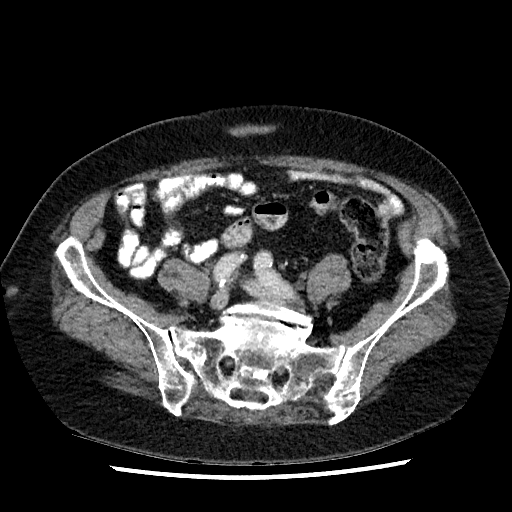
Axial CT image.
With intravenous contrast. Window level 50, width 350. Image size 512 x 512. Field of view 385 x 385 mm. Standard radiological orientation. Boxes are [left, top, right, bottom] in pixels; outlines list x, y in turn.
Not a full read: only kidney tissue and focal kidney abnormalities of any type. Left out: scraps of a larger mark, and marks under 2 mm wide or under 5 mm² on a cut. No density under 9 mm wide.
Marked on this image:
The slice lies below the level of the kidneys, by about 7 cm; no kidney tissue is cut.